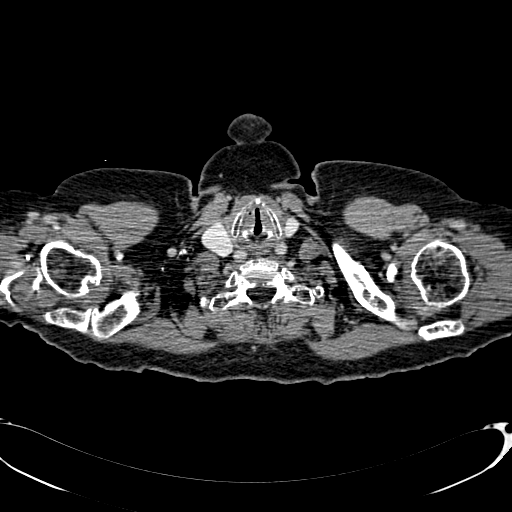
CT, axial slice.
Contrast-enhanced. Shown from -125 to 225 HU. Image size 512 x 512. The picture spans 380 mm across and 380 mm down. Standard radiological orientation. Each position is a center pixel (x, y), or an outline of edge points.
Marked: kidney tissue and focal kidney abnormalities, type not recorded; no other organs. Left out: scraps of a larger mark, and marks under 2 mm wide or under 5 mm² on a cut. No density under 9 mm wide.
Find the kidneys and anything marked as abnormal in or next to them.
No kidney is on this slice, which lies roughly 27 cm above the level of the kidneys.